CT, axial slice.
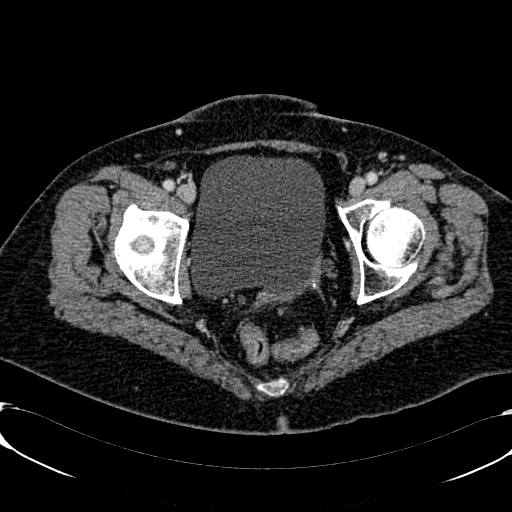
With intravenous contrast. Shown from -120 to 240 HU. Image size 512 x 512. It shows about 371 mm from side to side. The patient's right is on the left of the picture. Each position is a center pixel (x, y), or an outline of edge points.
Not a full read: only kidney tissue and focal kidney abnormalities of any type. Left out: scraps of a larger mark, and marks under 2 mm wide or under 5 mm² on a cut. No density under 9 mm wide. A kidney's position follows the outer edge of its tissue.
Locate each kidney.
No kidney is on this slice, which lies roughly 15 cm below the level of the kidneys.
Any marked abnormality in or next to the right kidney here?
No.
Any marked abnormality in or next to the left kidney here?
No.